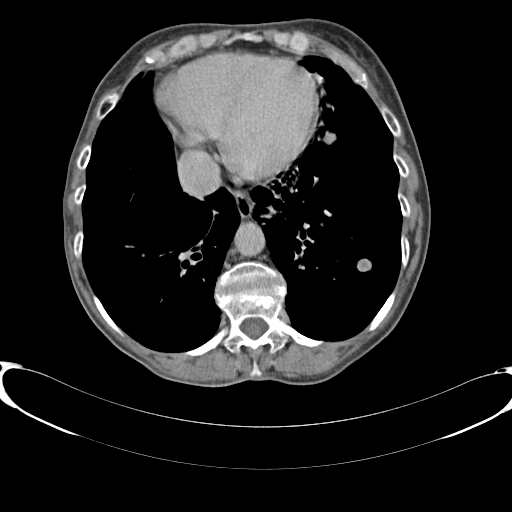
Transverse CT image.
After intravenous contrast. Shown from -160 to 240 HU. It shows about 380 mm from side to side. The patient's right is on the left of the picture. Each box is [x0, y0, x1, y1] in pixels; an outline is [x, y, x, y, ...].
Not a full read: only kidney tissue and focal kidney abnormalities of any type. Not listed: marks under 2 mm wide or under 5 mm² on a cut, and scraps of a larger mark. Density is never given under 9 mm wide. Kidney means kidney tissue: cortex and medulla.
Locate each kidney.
This slice is roughly 3 cm above the level of the kidneys and shows no kidney.
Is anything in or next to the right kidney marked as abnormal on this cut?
No.
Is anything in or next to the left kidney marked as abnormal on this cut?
No.